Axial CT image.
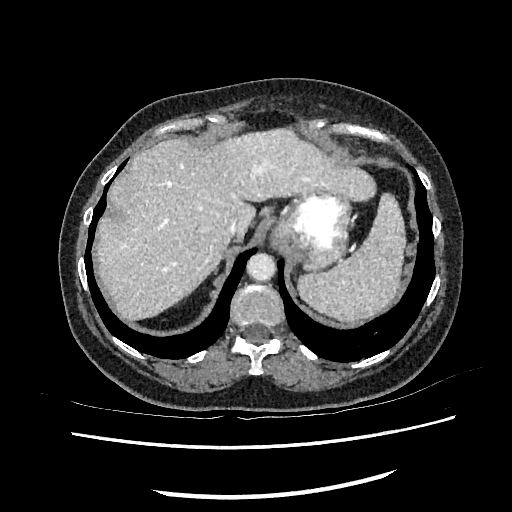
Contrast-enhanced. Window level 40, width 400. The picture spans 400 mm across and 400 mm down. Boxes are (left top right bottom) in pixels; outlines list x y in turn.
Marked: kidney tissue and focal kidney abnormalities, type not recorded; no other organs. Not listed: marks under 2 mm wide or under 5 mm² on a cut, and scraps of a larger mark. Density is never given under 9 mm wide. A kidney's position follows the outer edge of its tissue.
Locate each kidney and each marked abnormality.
The slice lies above the level of the kidneys, by less than 3 cm; no kidney tissue is cut.